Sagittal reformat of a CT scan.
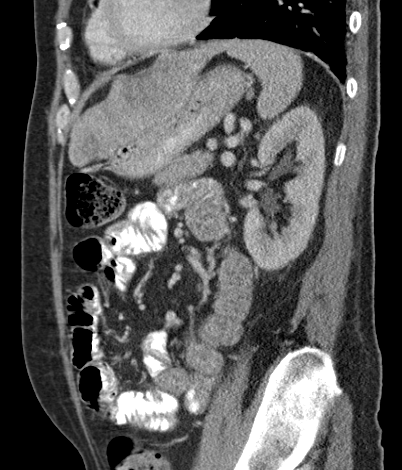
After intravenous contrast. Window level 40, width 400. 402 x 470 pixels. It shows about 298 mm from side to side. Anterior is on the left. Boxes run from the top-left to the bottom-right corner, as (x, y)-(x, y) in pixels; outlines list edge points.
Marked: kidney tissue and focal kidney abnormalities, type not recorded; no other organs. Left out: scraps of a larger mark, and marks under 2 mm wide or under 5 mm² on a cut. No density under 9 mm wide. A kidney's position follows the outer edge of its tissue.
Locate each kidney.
Left kidney tissue: (243, 104)-(328, 271).
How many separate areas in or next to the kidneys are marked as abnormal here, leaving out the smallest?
None to list on this cut.